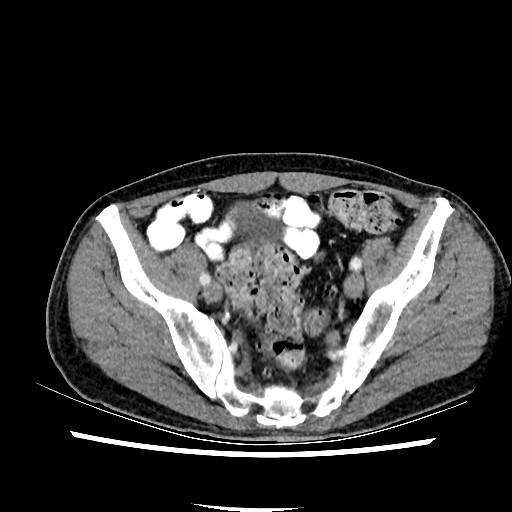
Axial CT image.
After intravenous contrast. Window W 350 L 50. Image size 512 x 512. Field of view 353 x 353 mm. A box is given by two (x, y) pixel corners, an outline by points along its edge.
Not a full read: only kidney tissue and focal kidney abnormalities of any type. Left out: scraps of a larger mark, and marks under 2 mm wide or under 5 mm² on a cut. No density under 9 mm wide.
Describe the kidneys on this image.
This slice is roughly 12 cm below the level of the kidneys and shows no kidney.